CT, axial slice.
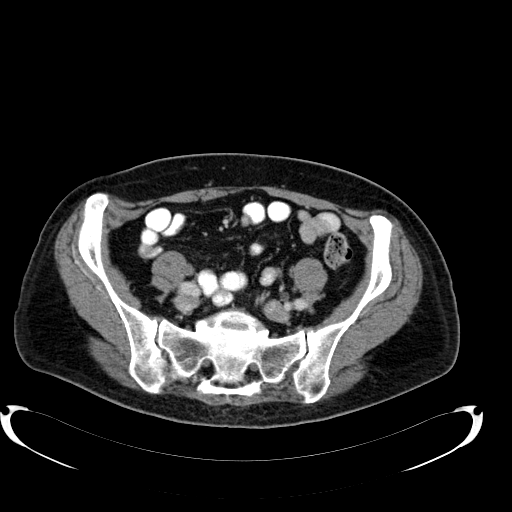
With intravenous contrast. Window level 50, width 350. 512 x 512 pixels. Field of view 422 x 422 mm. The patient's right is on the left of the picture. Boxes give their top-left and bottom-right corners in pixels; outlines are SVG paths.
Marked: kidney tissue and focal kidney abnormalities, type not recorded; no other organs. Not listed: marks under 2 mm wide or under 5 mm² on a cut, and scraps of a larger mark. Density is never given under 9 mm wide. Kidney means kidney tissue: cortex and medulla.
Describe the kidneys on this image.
No kidney is on this slice, which lies about 8 cm below the level of the kidneys.